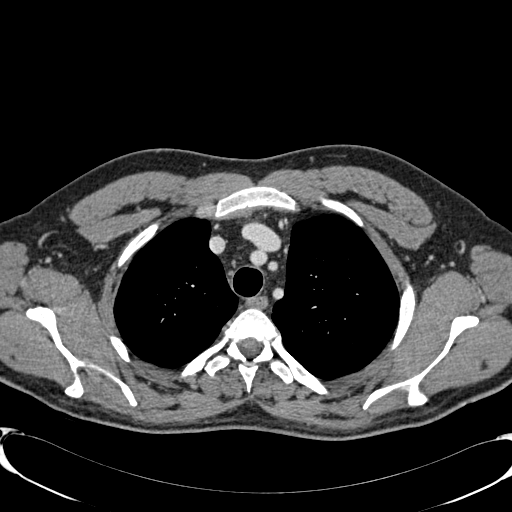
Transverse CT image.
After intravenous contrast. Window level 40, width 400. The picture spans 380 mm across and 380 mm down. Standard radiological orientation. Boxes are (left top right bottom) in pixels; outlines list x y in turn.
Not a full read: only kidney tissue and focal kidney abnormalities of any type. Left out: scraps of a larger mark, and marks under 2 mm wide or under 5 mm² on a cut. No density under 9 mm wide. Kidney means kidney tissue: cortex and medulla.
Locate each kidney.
No kidney is on this slice, which lies roughly 20 cm above the level of the kidneys.
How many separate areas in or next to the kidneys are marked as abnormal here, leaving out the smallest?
None.